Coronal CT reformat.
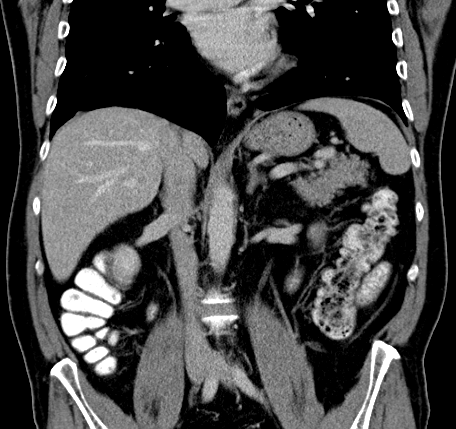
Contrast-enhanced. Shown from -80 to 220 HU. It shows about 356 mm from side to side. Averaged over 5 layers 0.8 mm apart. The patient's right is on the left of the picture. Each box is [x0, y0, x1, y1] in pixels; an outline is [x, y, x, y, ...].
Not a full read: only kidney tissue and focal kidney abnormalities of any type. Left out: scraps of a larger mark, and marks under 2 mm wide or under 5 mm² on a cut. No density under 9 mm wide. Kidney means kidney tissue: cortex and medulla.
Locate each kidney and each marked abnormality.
The right renal parenchyma is at [109, 244, 141, 282]. Left kidney tissue: [306, 223, 324, 244].
No focal lesion is recorded in either kidney on this cut.